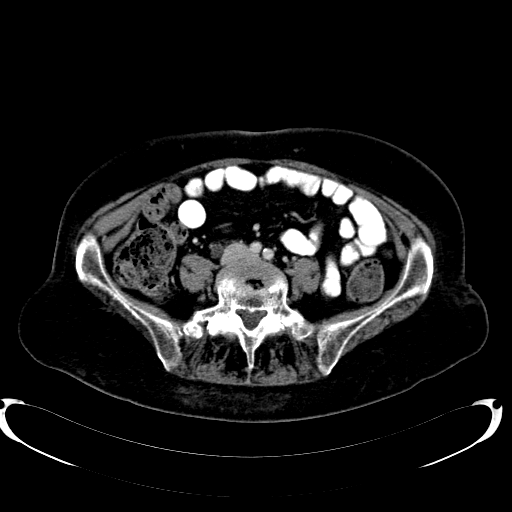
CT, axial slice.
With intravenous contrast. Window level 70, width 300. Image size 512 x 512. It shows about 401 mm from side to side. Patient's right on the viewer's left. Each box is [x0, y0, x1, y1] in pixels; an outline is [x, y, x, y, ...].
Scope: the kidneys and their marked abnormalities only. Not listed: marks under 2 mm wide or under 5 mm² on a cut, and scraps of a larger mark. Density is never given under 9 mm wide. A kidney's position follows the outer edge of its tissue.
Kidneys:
The slice lies below the level of the kidneys, by less than 3 cm; no kidney tissue is cut.